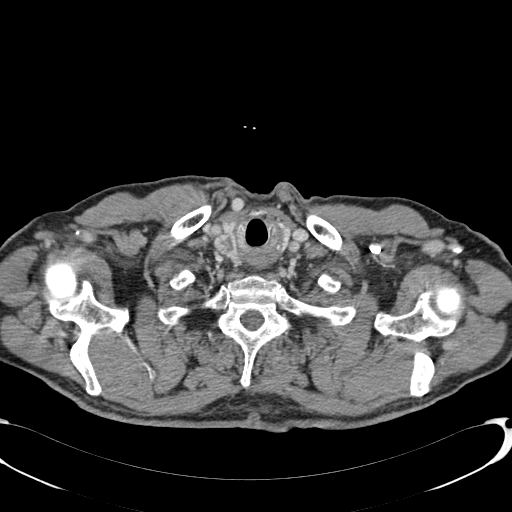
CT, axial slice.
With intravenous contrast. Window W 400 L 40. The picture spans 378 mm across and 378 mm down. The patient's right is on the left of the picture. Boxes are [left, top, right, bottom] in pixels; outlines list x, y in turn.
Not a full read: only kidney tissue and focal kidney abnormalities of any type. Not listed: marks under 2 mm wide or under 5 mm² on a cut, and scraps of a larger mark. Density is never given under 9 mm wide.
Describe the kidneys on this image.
The slice lies above the level of the kidneys, by about 30 cm; no kidney tissue is cut.